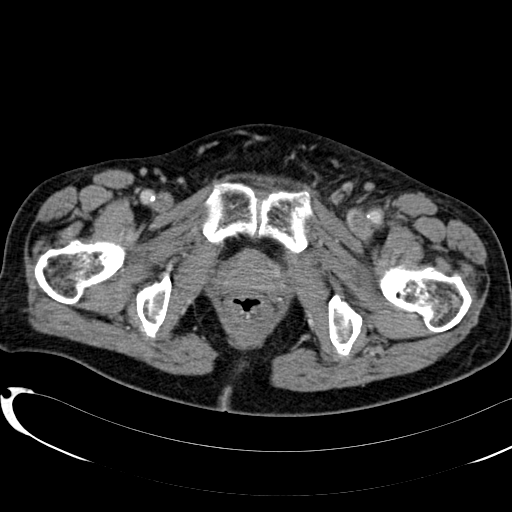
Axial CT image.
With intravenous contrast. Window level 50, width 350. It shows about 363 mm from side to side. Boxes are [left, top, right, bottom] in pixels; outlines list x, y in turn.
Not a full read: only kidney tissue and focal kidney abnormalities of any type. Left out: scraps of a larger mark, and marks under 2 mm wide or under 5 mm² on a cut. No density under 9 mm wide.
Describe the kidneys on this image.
This slice is roughly 15 cm below the level of the kidneys and shows no kidney.